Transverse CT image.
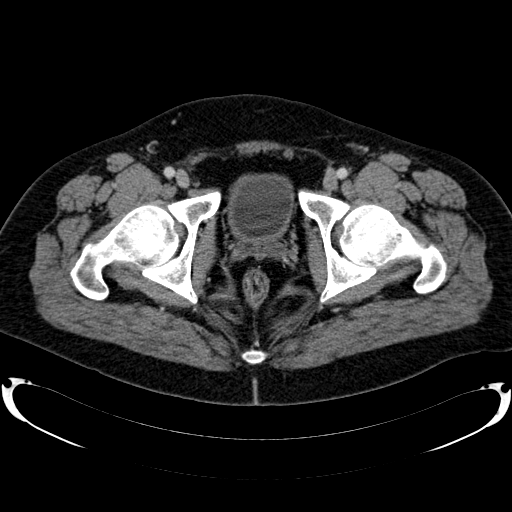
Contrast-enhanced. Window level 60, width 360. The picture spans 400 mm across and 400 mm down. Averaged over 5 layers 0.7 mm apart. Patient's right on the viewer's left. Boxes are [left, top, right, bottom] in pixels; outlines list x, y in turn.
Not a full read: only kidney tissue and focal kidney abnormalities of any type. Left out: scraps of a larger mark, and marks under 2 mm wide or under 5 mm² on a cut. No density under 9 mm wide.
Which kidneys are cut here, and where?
The slice lies below the level of the kidneys, by about 19 cm; no kidney tissue is cut.
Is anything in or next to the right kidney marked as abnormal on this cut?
No.
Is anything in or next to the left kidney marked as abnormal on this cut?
No.